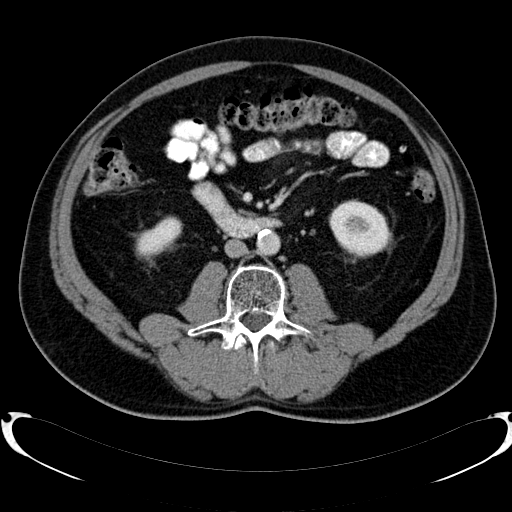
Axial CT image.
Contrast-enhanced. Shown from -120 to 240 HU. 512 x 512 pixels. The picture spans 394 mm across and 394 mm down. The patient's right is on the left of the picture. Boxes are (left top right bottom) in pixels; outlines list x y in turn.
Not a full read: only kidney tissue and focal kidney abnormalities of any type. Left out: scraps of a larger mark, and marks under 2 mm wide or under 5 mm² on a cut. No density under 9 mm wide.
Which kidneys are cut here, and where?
Right kidney tissue: outline (166 218 177 219 181 224 180 232 170 244 163 247 153 256 145 257 140 255 137 246 142 236 148 231 153 229 162 220), cut through its lower third. Left kidney tissue: outline (351 202 359 202 370 205 384 216 388 241 382 250 369 254 352 253 343 247 336 238 330 219 335 210 339 206), at the level of its lower third.
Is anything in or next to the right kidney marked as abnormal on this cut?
No. No focal lesion is recorded in the right kidney on this cut.
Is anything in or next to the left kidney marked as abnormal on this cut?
No. No focal abnormality is marked in the left kidney on this image.